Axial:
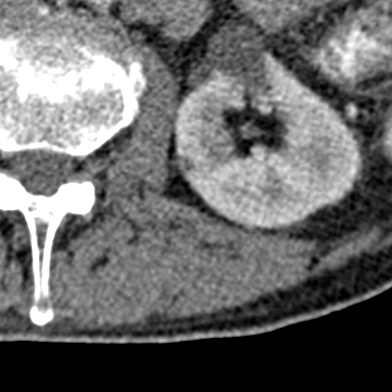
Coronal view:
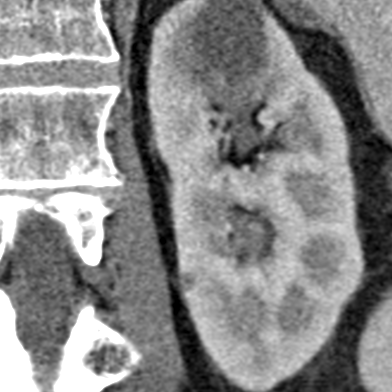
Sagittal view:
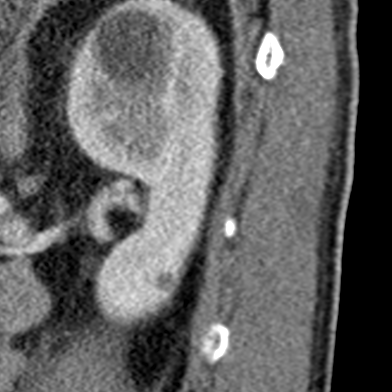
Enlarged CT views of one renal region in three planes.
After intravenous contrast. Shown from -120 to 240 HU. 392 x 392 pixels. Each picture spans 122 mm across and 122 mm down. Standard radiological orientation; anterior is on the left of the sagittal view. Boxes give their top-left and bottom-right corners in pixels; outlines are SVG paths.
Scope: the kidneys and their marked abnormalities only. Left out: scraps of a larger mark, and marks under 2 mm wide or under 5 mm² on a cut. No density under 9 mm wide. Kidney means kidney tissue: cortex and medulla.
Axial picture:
Left kidney tissue: outline M263 46L271 51L273 56L292 77H297L306 86L313 89L318 96H321L342 117L359 146V179L352 188V191L338 205L325 208L318 215L306 220L302 224L292 227H248L246 225L235 224L222 215H217L195 193L185 178L186 172L194 164L192 159L187 156L179 158L176 150L178 111L183 106L185 99L192 95L197 87L203 86L214 75L215 67L223 72H235L240 77L243 85L249 89L260 86L266 80V71L262 58Z.
- 5 mm lesion of the left kidney, medial part, at x1=176 y1=154 x2=196 y2=174.
- The left kidney has a lesion of 22 mm, anterior part, at x1=207 y1=22 x2=268 y2=91; about 10 HU inside, close to water in density, hypodense to the adjacent parenchyma (115 HU).
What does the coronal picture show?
Left kidney tissue: outline M186 0H206L200 9L190 32V53L180 63L190 79L199 82L231 81L246 78L263 67L266 64L265 18L261 8L266 6L293 43L317 84L325 89L335 113L342 120L347 134L346 144L350 153V167L354 183V220L355 226L359 231L364 254V274L345 306L335 331L324 344L321 352L297 375L281 382L269 391H247L224 377L215 368L213 362L205 352L202 339L196 331L193 317L185 296L193 279L190 275L182 273L178 269L173 210L169 205V175L166 164L158 153L153 134L147 59L150 41L158 19L169 9Z.
6 mm lesion of the left kidney, medial part, at x1=177 y1=271 x2=195 y2=293.
Lesion of the left kidney, at x1=178 y1=0 x2=269 y2=84; partly outside the picture.
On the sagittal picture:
Left kidney tissue: outline M129 0H167L195 9L205 19L219 48L224 62V81L218 121V150L215 159V173L211 181L205 219L201 225L195 249L189 255L179 279H175L168 273L160 277L158 281L160 287L164 291L170 292L169 298L162 308L146 317L139 324L123 325L116 322L114 317L105 310L99 299V270L115 246L140 226L146 206V189L141 183L131 178L110 174L99 169L86 155L83 146L73 134L72 123L65 113V79L73 47L76 41L86 31H91L92 61L116 83L124 86H141L157 81L166 74L169 62L162 49V30L158 23L143 11L120 8V3Z.
- 28 mm lesion of the left kidney, anterior upper pole, at x1=89 y1=7 x2=171 y2=88.
- Lesion of the left kidney, posterior part, 6 mm, at x1=156 y1=271 x2=175 y2=293.
Axial x1=176 y1=154 x2=196 y2=174, coronal x1=177 y1=271 x2=195 y2=293 and sagittal x1=156 y1=271 x2=175 y2=293 show the same lesion: left kidney, medial part, at the junction of the lower pole and interpolar region, 5 mm wide, 5 mm deep and 6 mm tall on these cuts.